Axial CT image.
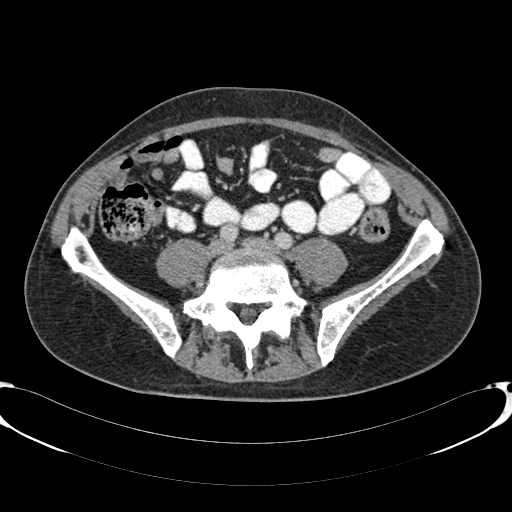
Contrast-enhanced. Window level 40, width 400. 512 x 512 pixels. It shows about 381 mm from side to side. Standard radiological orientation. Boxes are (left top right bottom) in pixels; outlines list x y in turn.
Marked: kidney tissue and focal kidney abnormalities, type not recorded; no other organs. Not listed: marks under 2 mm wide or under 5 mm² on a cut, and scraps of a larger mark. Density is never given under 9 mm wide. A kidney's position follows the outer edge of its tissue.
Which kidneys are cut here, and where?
No kidney is on this slice, which lies roughly 6 cm below the level of the kidneys.
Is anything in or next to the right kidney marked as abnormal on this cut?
No.
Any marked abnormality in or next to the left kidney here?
No.